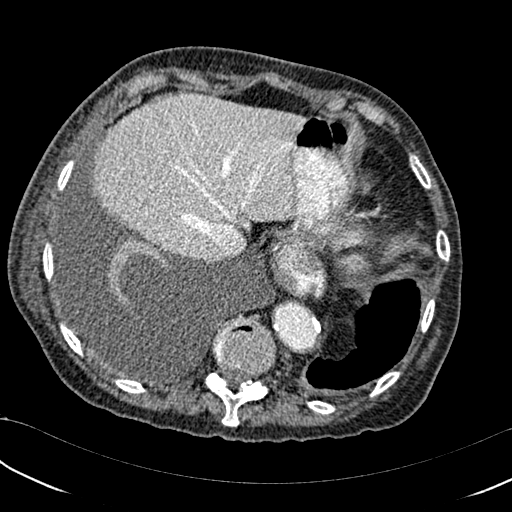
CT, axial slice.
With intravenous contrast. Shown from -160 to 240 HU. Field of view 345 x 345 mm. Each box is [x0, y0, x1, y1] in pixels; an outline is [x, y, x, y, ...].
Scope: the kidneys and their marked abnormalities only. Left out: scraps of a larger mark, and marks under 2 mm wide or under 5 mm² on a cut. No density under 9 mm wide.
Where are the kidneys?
No kidney is on this slice, which lies less than 3 cm above the level of the kidney.
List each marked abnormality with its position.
None.